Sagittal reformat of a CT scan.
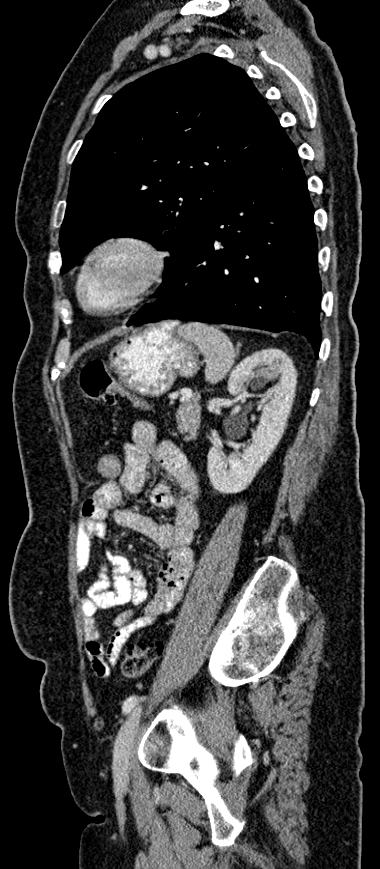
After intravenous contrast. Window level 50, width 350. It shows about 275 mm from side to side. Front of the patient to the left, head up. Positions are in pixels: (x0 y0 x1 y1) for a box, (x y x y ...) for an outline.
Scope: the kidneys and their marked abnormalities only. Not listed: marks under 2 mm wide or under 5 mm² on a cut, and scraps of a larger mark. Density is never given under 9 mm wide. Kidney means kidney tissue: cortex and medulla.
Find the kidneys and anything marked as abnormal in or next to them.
Left kidney tissue: (206 346 300 496).
No focal abnormality is marked in the left kidney on this image.